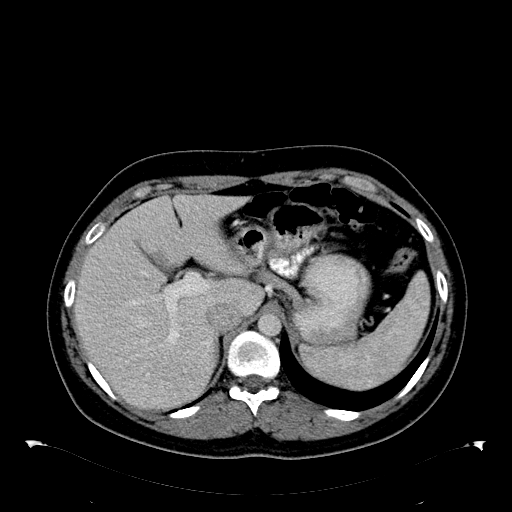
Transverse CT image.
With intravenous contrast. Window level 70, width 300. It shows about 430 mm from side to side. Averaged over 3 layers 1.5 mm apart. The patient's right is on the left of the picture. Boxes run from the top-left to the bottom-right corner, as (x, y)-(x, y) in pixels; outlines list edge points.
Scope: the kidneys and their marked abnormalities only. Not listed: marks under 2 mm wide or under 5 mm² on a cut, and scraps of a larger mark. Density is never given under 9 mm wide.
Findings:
The slice lies above the level of the kidneys, by less than 3 cm; no kidney tissue is cut.